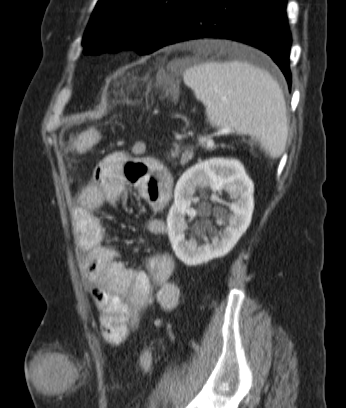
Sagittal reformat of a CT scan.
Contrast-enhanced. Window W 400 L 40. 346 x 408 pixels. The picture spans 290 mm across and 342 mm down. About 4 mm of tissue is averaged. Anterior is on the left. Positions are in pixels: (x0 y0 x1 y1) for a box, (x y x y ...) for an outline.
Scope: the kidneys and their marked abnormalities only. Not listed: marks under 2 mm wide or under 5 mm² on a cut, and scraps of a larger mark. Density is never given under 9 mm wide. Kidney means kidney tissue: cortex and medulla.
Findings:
Left kidney tissue: outline (213 157 236 159 245 168 254 186 254 204 252 218 245 233 235 244 233 249 225 256 215 260 211 260 208 263 199 266 186 266 178 258 172 249 171 242 167 234 167 216 173 205 174 190 180 177 185 170 187 170 199 161 210 159).
| Finding and side | Description | Size on this cut | Attenuation | Position |
|---|---|---|---|---|
| area marked in the renal sinus, left kidney | as with every area marked in the sinus, lesion and collecting system are not told apart | - | attenuation near 5 HU, close to water in density | (191 219 215 237) |
| area marked in the renal sinus, left kidney | - | - | attenuation near 10 HU, darker than the nearby kidney tissue (about 100 HU) | outline (196 202 206 202 210 207 211 206 223 206 223 208 227 210 228 214 223 218 217 218 212 215 200 216 199 213 194 211 199 208 198 205 195 204) |
| area marked in the renal sinus, left kidney | - | - | - | (198 190 212 200) |